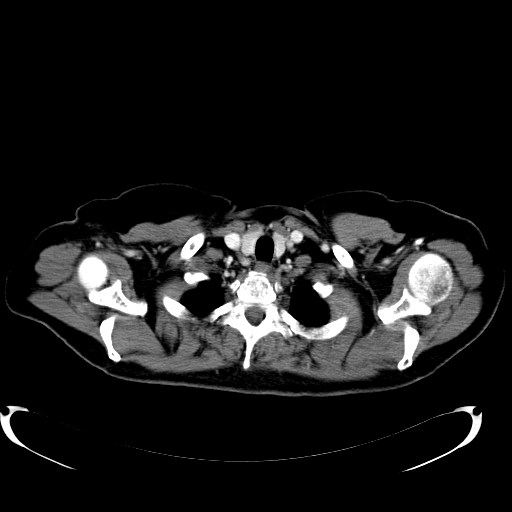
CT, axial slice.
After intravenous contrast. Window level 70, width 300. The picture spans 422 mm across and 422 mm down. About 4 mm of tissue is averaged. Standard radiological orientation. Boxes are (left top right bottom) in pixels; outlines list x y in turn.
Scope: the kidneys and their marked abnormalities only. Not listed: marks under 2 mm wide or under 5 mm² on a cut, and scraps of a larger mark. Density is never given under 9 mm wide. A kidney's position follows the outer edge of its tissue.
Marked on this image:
No kidney is on this slice, which lies roughly 22 cm above the level of the kidneys.